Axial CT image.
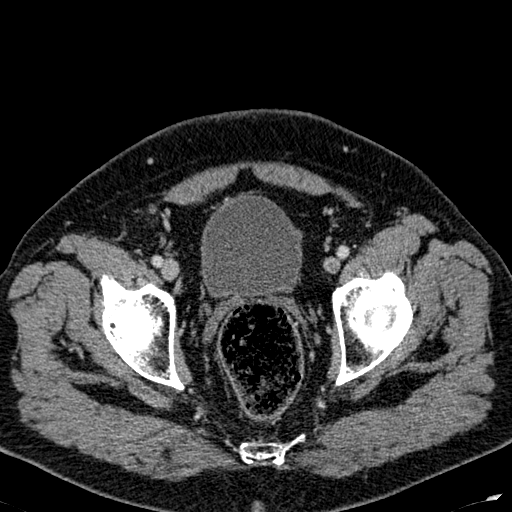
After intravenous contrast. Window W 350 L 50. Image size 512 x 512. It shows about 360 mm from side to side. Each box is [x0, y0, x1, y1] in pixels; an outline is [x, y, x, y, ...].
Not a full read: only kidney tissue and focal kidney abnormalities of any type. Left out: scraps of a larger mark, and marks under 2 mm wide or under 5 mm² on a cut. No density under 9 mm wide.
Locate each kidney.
No kidney is on this slice, which lies about 16 cm below the level of the kidneys.
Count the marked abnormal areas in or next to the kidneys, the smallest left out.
None.